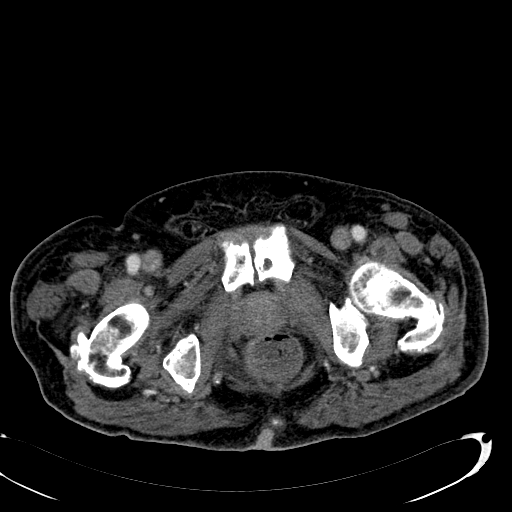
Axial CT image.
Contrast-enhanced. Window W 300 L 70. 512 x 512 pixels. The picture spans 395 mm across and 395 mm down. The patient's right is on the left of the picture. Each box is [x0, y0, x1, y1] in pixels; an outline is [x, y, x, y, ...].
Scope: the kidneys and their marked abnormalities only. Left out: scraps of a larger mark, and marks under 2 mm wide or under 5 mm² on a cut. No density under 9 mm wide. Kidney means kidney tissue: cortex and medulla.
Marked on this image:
This slice is about 15 cm below the level of the kidneys and shows no kidney.